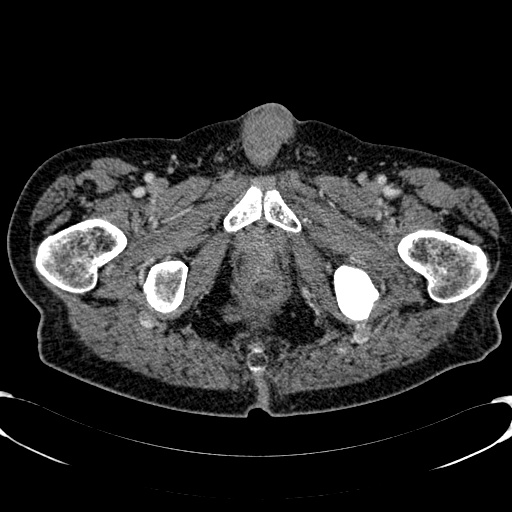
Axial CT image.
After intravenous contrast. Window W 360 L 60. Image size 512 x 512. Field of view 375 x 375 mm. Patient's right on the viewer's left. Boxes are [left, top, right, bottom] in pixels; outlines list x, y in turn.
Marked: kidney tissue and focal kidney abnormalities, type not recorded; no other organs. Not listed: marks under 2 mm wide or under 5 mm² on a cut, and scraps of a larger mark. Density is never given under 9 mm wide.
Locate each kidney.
No kidney is on this slice, which lies about 21 cm below the level of the kidneys.
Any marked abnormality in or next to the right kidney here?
No.
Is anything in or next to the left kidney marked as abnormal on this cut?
No.